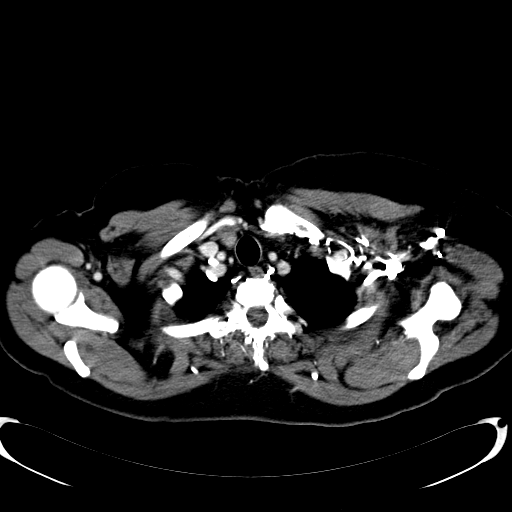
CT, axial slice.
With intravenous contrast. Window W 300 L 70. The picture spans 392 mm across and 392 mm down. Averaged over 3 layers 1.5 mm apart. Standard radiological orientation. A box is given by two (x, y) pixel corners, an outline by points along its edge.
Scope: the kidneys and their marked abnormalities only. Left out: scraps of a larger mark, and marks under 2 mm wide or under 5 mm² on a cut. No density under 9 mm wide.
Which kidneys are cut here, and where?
This slice is about 27 cm above the level of the kidneys and shows no kidney.
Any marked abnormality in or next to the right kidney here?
No.
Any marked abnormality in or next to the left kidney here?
No.